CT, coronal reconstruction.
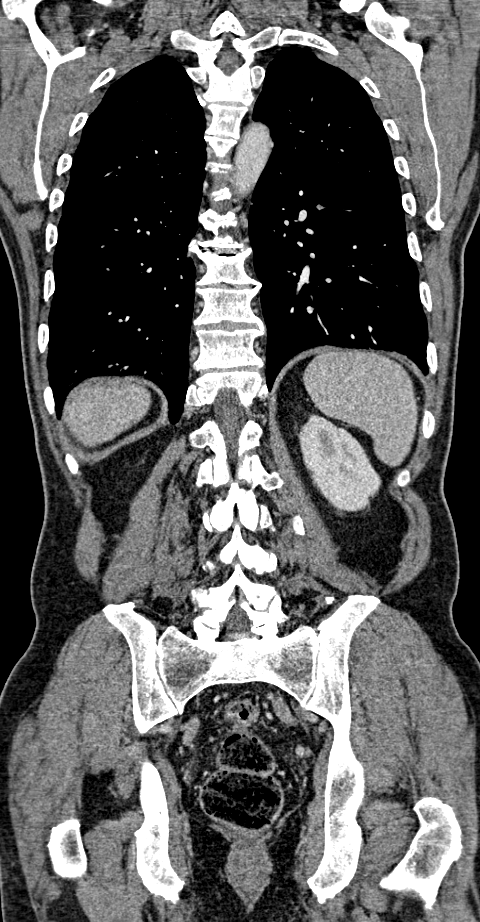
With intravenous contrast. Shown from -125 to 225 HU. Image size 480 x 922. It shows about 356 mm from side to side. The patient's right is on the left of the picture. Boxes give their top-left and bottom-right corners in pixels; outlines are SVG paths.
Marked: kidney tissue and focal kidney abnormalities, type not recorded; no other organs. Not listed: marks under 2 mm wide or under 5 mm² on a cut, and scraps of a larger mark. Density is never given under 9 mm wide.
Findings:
The right kidney is not seen on this cut. Left kidney tissue: outline M312 417L325 419L340 430L353 437L379 477V491L370 499L368 506L361 511H343L331 504L326 499L324 493L317 486L305 468L301 452L300 434L303 432L305 426Z.
No focal abnormality is marked in the left kidney on this image.